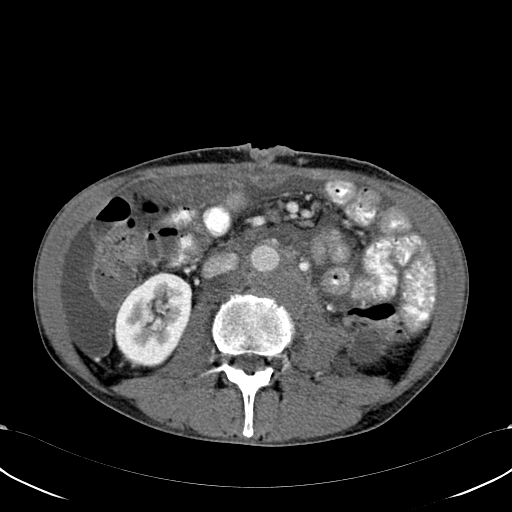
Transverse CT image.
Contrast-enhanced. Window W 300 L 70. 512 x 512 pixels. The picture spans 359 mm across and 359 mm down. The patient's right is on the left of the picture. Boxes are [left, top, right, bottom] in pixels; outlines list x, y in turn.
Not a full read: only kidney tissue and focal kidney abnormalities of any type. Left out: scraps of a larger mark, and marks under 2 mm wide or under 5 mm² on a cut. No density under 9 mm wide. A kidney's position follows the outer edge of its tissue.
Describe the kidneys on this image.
Right kidney tissue: outline [161, 273, 168, 273, 178, 277, 182, 277, 181, 279, 187, 282, 188, 286, 191, 288, 190, 318, 188, 319, 187, 325, 185, 326, 183, 335, 181, 336, 177, 347, 165, 359, 165, 361, 161, 364, 156, 365, 155, 367, 143, 367, 142, 365, 135, 365, 132, 362, 128, 361, 126, 356, 118, 347, 117, 317, 121, 305, 124, 303, 128, 295, 134, 290, 136, 290, 145, 281], at the level of its lower pole. The left renal fossa holds no kidney.
The right kidney shows no marked focal lesion here.